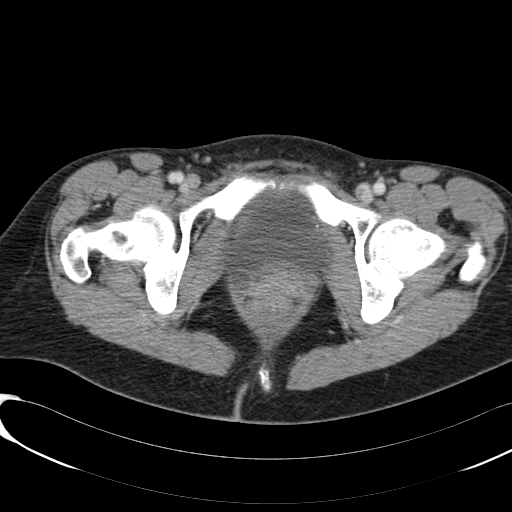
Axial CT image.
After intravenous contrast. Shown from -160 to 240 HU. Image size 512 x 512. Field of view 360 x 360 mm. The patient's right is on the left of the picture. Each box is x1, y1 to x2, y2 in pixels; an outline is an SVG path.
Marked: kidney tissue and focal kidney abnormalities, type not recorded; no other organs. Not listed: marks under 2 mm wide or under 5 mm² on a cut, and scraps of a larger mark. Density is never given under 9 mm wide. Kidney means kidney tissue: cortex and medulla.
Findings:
The slice lies below the level of the kidneys, by about 17 cm; no kidney tissue is cut.